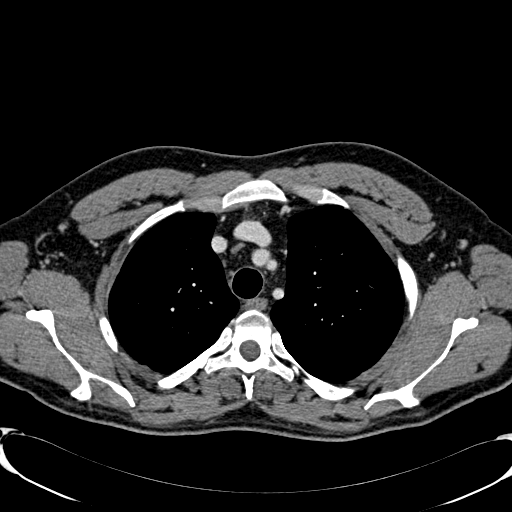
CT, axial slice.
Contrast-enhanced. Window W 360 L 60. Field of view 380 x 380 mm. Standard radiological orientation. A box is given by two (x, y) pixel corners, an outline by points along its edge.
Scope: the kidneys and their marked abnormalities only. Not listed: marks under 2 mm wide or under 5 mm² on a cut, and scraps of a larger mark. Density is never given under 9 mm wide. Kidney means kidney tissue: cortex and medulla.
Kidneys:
This slice is about 20 cm above the level of the kidneys and shows no kidney.